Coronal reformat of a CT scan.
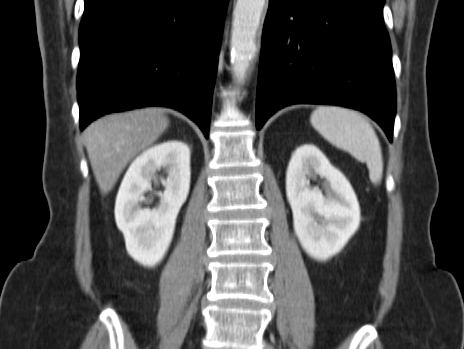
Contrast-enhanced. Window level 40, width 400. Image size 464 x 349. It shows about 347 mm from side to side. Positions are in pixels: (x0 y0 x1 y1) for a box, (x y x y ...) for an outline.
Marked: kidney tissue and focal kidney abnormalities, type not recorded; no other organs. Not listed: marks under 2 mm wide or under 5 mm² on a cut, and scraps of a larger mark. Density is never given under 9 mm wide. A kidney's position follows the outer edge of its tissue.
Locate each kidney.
The right renal parenchyma is at (113 138 193 269). The left renal parenchyma is at (284 142 362 263).
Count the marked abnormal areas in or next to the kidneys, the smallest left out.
None.
No focal abnormality is marked in either kidney on this image.